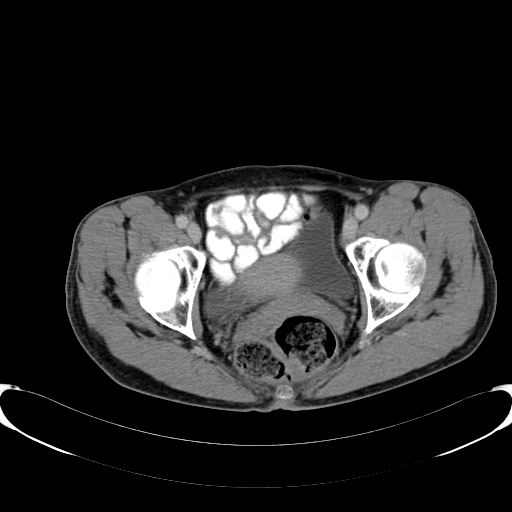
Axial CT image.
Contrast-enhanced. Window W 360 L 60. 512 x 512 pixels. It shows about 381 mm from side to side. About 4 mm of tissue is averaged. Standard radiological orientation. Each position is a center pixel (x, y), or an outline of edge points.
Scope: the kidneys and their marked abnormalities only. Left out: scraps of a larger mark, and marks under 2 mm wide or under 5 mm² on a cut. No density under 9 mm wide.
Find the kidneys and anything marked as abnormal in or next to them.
The slice lies below the level of the kidneys, by roughly 12 cm; no kidney tissue is cut.